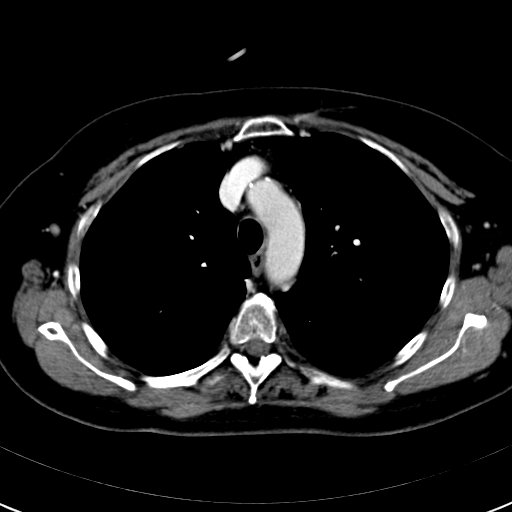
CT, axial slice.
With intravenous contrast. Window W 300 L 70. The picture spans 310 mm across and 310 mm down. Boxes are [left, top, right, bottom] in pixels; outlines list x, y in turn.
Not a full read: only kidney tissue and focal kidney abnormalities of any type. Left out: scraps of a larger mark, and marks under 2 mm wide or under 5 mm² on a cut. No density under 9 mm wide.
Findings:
The slice lies above the level of the kidneys, by roughly 18 cm; no kidney tissue is cut.